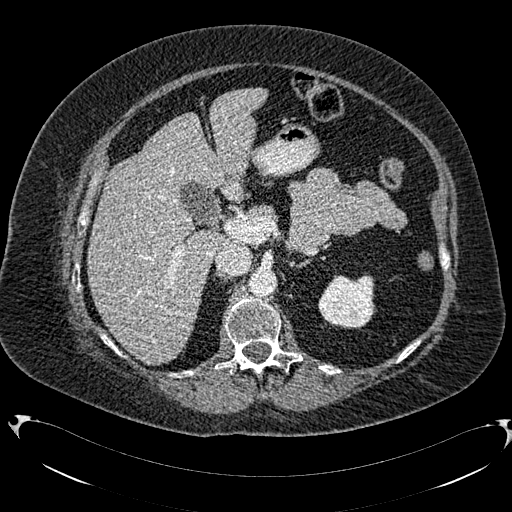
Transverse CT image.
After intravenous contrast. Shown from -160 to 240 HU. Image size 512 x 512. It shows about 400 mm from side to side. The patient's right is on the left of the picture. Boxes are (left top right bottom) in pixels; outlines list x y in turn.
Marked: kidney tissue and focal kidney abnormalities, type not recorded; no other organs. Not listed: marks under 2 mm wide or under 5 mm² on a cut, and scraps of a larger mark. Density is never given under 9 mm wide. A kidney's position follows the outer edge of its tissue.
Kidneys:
The right kidney is not seen on this cut. The left renal parenchyma is at (318 276 374 330), cut through its upper pole.